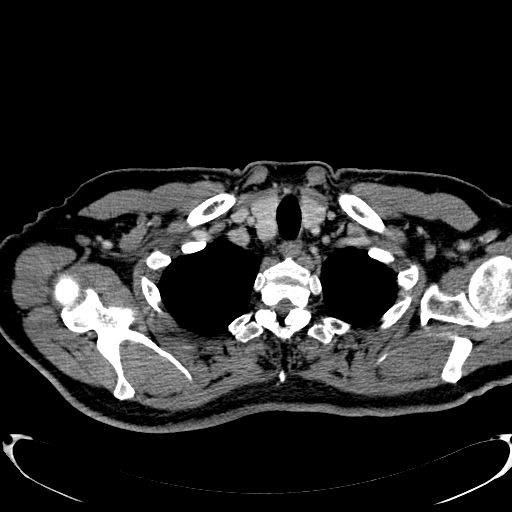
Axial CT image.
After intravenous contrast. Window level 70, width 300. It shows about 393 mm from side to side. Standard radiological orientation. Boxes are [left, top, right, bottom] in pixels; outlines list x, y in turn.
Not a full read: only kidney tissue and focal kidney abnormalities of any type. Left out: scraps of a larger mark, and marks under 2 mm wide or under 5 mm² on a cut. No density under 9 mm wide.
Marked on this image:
The slice lies above the level of the kidneys, by about 28 cm; no kidney tissue is cut.